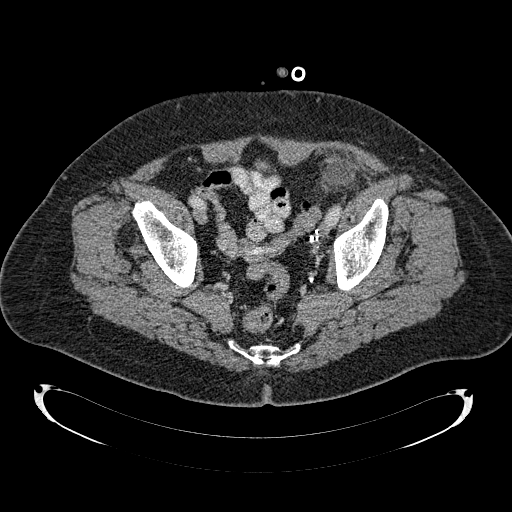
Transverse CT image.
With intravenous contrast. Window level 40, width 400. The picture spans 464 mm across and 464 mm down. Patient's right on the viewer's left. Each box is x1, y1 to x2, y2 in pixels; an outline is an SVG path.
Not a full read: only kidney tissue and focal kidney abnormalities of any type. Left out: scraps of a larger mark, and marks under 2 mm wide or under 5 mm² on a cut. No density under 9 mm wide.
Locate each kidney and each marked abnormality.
No kidney is on this slice, which lies roughly 15 cm below the level of the kidneys.